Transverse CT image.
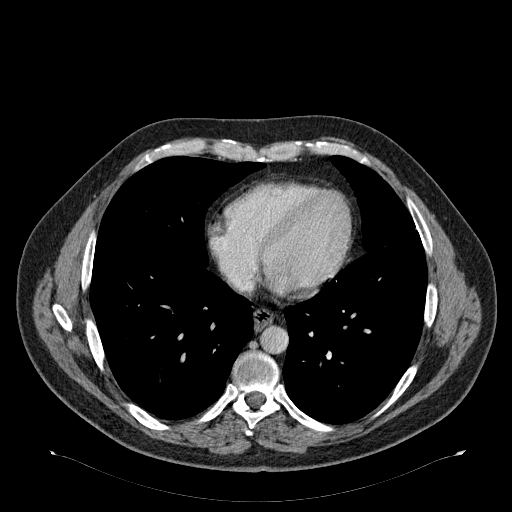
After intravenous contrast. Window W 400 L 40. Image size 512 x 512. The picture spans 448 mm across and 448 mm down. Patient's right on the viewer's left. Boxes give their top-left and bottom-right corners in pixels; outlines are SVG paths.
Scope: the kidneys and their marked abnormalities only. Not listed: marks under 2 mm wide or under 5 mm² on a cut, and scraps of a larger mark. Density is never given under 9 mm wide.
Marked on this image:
This slice is about 10 cm above the level of the kidneys and shows no kidney.